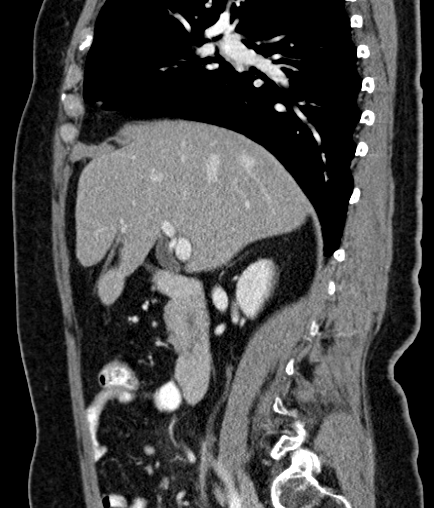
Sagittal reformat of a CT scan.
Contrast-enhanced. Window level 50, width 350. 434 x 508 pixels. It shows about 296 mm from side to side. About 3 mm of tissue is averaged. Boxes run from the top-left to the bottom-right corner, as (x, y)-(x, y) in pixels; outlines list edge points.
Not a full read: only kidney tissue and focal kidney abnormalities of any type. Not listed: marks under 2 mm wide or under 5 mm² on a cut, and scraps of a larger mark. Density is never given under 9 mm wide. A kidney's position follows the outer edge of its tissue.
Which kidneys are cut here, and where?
Right kidney tissue: outline (262, 260) (270, 261) (273, 264) (274, 276) (272, 279) (271, 288) (262, 305) (261, 310) (254, 317) (249, 317) (240, 308) (237, 296) (238, 282) (240, 276) (245, 270) (255, 262).
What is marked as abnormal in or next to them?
The right kidney shows no marked abnormality here.